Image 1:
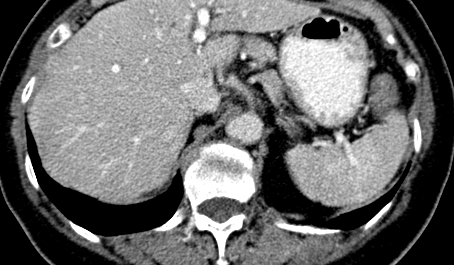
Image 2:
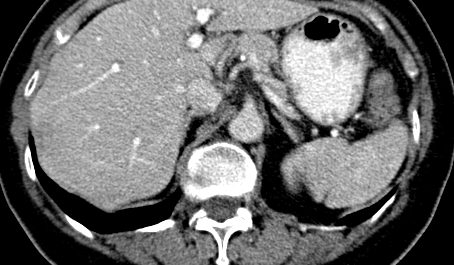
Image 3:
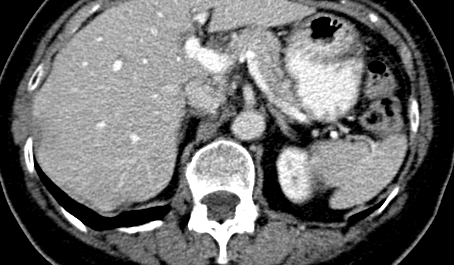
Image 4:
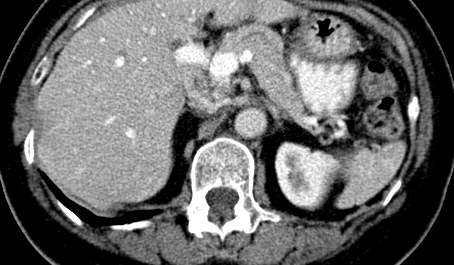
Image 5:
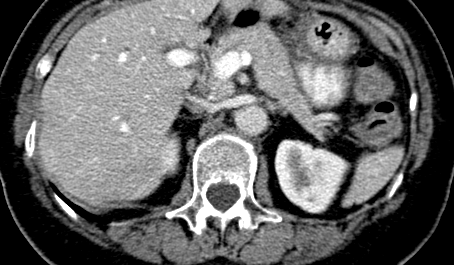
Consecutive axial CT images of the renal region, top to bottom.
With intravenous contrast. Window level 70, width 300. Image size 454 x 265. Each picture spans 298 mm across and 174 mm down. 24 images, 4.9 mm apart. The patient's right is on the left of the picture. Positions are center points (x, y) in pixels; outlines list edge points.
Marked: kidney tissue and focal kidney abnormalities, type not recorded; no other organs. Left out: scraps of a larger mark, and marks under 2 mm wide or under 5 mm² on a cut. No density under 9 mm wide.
The left kidney comes into view on image 2. Right kidney: first seen on image 5. Image 3: left kidney center (295, 175). Images 1 to 5: no focal lesion recorded.
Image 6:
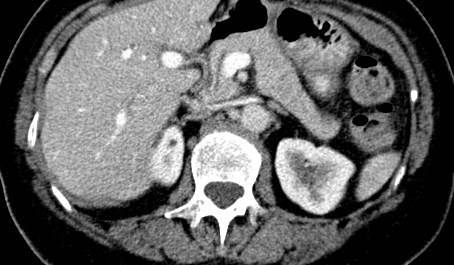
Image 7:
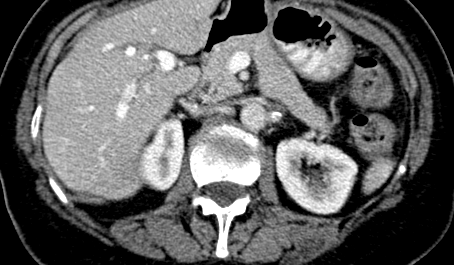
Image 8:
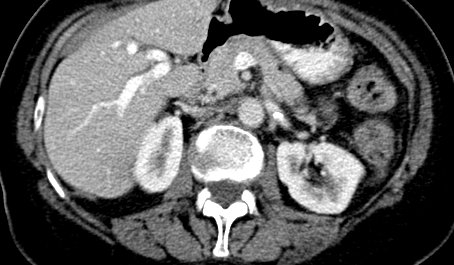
On image 8, right kidney center (158, 154) and left kidney center (320, 178). Images 6 to 8: no focal lesion recorded.
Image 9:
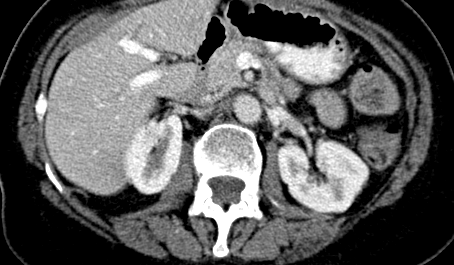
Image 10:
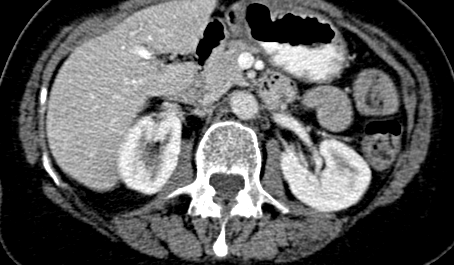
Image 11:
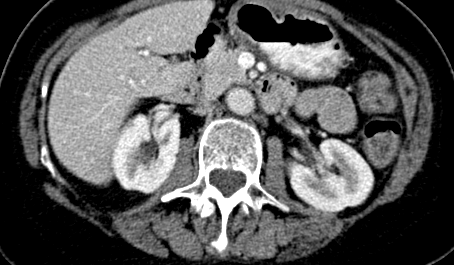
On image 9, right kidney center (154, 154) and left kidney center (323, 177). No focal lesion is marked on images 9 to 11.
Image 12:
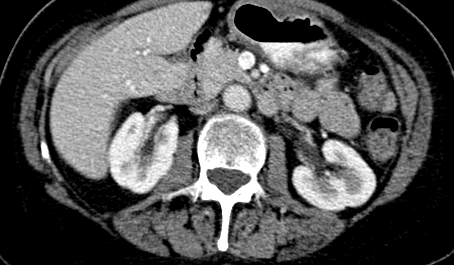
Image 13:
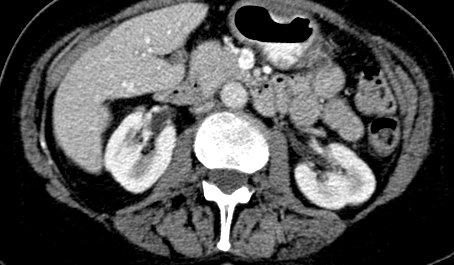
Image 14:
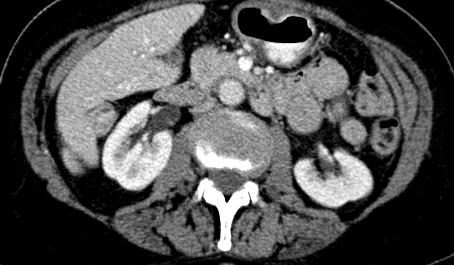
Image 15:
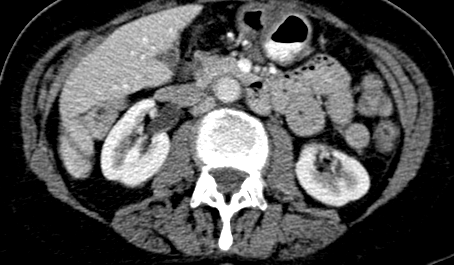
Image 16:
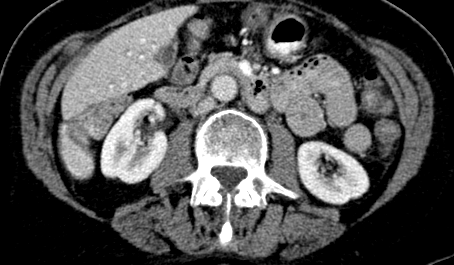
On image 14, right kidney center (137, 145) and left kidney center (333, 178). Images 12 to 16: no focal lesion recorded.
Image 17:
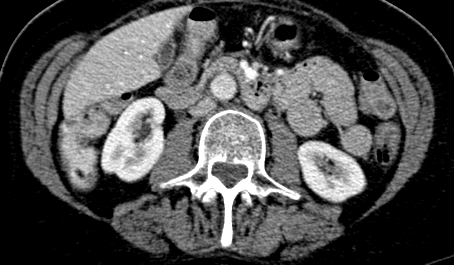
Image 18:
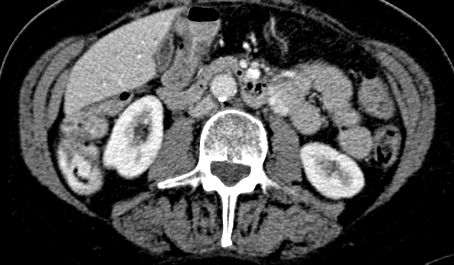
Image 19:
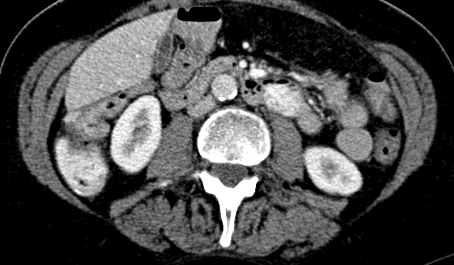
On image 17, right kidney center (133, 140) and left kidney center (332, 171). Images 17 to 19: no focal lesion recorded.
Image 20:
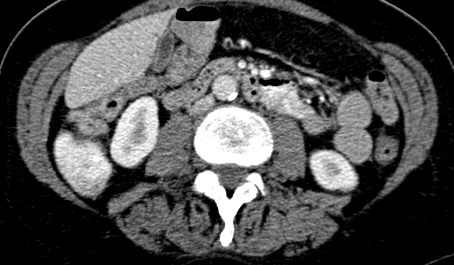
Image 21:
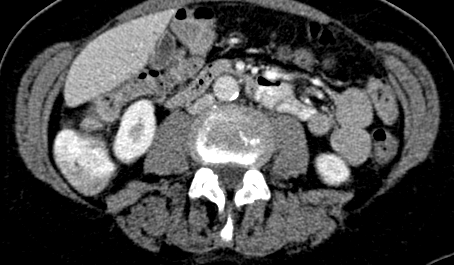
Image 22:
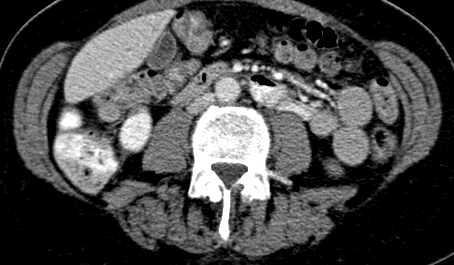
Image 21: right kidney center (134, 132) and left kidney center (333, 169). No focal lesion is marked on images 20 to 22. Left kidney: last seen on image 21.
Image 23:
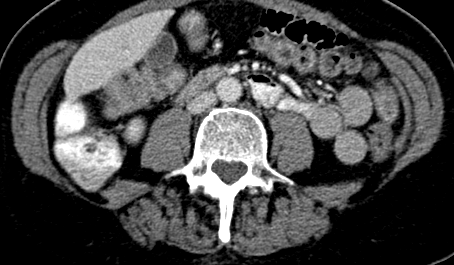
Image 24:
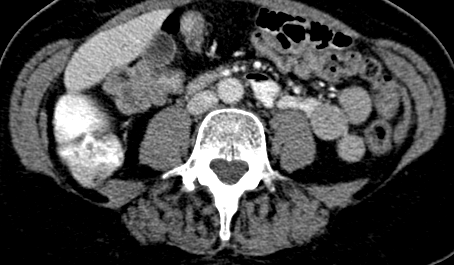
Image 23: right kidney center (135, 129). No focal lesion is marked on images 23 to 24. The right kidney ends on image 23.
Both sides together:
The right kidney measures about 10 cm from pole to pole (tissue volume about 110 mL), with no marked focal lesions.
The left kidney measures about 10.5 cm from pole to pole (tissue volume about 120 mL), with no marked focal lesions.